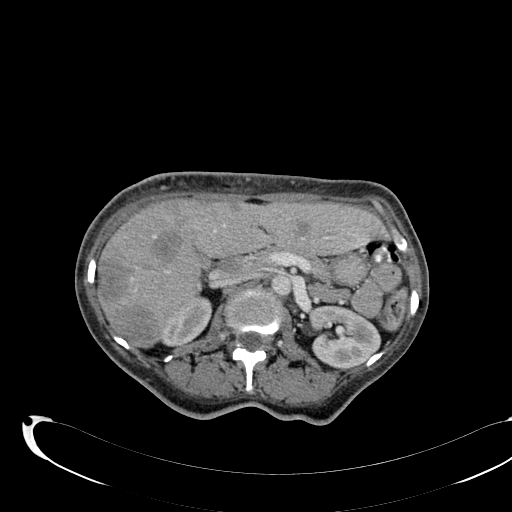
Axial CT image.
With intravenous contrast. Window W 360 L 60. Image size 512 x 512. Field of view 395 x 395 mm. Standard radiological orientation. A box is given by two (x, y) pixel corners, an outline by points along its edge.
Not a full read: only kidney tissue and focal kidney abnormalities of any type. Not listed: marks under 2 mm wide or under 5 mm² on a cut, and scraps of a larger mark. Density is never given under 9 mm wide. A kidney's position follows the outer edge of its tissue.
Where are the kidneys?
Right kidney tissue: outline (199, 299) (205, 299) (211, 306) (211, 314) (204, 331) (199, 336) (181, 345) (170, 346) (164, 343) (162, 340) (162, 331) (166, 324) (173, 316) (182, 309) (191, 305), at the level of its upper pole. Left kidney tissue: outline (325, 306) (338, 306) (351, 310) (358, 315) (362, 315) (378, 332) (380, 336) (380, 344) (373, 354) (363, 363) (353, 367) (336, 367) (323, 362) (314, 353) (314, 341) (315, 338) (318, 336) (327, 336) (333, 342) (342, 338) (348, 338) (350, 336) (349, 332) (345, 326) (337, 320) (326, 320) (321, 324) (321, 327) (319, 328) (312, 326) (311, 316) (313, 310) (318, 307).
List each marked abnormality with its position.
No lesion is recorded in either kidney on this cut.